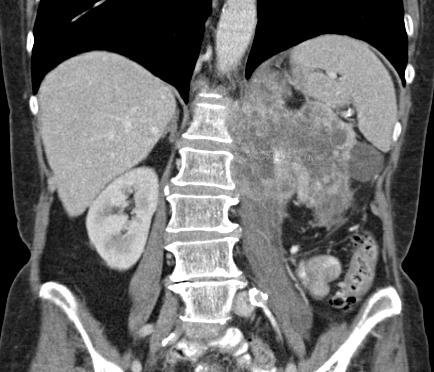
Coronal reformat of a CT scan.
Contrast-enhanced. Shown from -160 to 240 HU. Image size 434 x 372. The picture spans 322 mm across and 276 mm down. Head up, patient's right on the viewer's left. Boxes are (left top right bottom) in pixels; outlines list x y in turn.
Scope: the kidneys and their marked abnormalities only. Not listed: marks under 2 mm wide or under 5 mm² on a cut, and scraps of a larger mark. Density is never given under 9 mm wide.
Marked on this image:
Right kidney tissue: (84 165 161 272). The left renal fossa holds no kidney.